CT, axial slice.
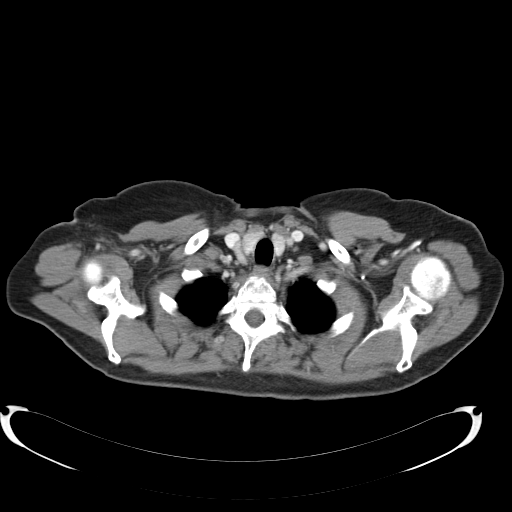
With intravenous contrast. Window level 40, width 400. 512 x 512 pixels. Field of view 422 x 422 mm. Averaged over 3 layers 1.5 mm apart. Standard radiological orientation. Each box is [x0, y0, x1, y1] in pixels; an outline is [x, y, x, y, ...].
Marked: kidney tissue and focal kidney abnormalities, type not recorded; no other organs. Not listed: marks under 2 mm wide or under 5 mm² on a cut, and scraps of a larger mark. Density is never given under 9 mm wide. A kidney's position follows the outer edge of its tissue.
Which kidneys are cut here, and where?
The slice lies above the level of the kidneys, by roughly 22 cm; no kidney tissue is cut.
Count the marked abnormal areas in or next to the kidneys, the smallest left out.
None.